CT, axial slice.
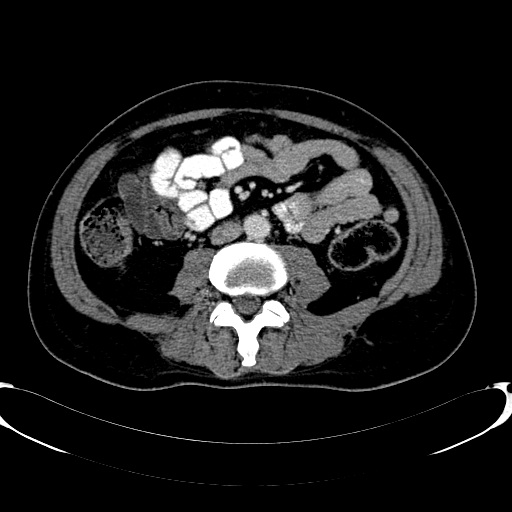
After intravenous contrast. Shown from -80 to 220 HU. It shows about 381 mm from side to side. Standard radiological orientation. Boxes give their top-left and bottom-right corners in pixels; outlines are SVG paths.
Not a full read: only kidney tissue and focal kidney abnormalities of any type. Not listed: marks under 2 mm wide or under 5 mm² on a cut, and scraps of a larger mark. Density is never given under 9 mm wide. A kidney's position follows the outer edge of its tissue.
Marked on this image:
No kidney is on this slice, which lies less than 3 cm below the level of the kidneys.